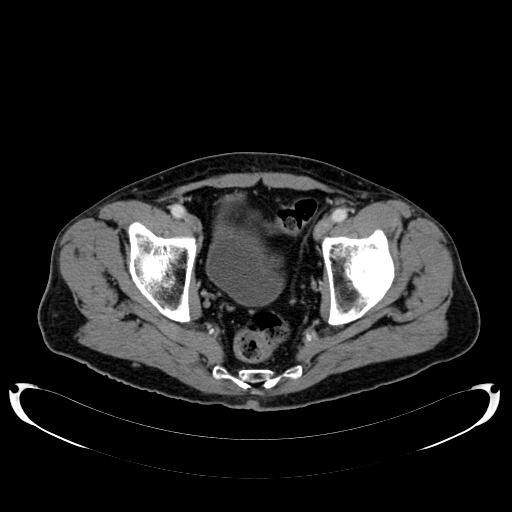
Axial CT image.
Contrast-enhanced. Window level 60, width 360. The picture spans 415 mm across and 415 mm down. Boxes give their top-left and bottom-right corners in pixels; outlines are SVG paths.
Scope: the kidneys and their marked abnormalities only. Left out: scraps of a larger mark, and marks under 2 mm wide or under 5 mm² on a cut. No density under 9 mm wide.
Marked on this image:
This slice is roughly 15 cm below the level of the kidneys and shows no kidney.